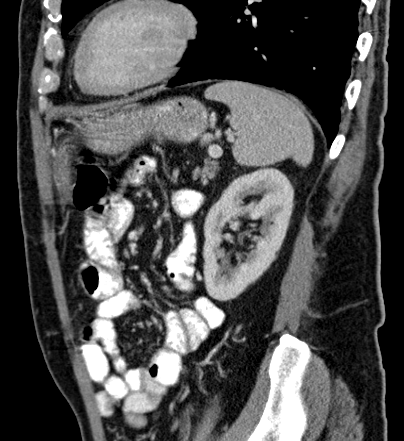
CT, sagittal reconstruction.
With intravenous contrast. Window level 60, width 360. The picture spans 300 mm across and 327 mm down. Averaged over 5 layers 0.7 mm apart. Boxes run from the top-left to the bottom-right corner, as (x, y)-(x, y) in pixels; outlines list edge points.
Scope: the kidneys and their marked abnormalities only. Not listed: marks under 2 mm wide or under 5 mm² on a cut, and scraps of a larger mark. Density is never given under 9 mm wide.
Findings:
Left kidney tissue: outline (259, 170) (271, 170) (278, 172) (286, 176) (290, 182) (294, 193) (293, 211) (290, 216) (288, 230) (282, 241) (282, 245) (266, 271) (251, 283) (241, 294) (233, 298) (230, 298) (226, 301) (219, 301) (209, 295) (204, 280) (204, 228) (206, 218) (211, 208) (235, 179) (246, 173).
The left kidney shows no marked focal abnormality here.